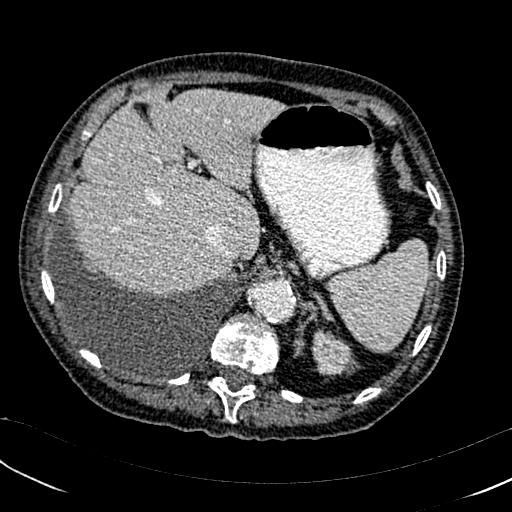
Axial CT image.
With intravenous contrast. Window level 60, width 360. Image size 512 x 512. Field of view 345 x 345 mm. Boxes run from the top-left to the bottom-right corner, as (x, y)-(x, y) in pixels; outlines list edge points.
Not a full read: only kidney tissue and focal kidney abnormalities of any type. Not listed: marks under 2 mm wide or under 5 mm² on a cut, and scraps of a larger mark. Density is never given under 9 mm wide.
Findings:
No right kidney on this image. Left kidney tissue: outline (318, 331) (324, 331) (326, 334) (331, 332) (338, 340) (343, 341) (352, 350) (352, 364) (347, 370) (339, 372) (338, 374) (334, 375) (325, 375) (319, 372) (318, 363) (316, 362) (315, 357) (313, 356) (312, 349) (313, 338) (315, 337) (315, 334); the slice crosses its upper third.
No focal abnormality is marked in the left kidney on this image.